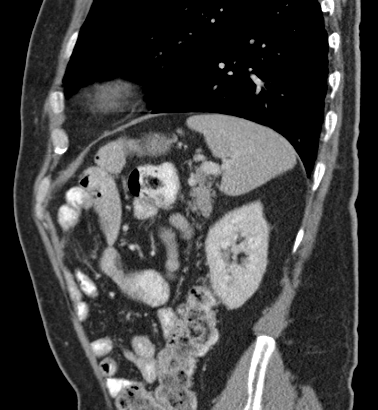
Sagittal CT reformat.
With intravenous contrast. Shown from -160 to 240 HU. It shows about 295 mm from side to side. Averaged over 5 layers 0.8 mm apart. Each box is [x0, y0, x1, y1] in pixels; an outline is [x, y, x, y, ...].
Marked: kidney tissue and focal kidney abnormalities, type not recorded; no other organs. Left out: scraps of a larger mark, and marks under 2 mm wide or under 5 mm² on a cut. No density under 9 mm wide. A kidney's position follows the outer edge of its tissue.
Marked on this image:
Left kidney [204, 202, 271, 311].
No focal abnormality is marked in the left kidney on this image.